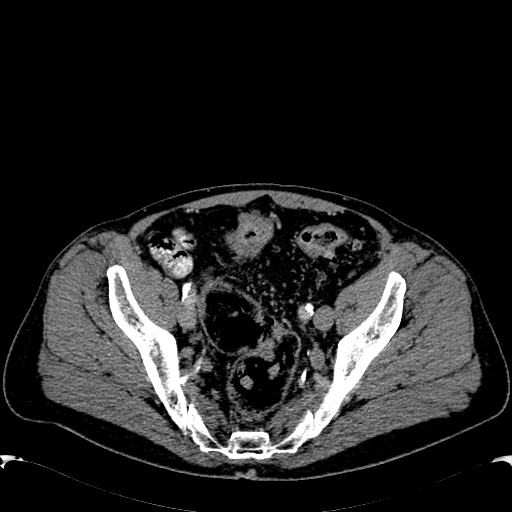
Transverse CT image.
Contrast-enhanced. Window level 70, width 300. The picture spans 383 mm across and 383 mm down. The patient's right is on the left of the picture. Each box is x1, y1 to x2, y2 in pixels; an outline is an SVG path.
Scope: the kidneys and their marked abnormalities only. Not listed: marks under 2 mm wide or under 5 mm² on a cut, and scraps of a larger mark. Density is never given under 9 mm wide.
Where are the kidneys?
The slice lies below the level of the kidneys, by about 12 cm; no kidney tissue is cut.
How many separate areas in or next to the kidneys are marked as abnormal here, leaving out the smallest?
None.